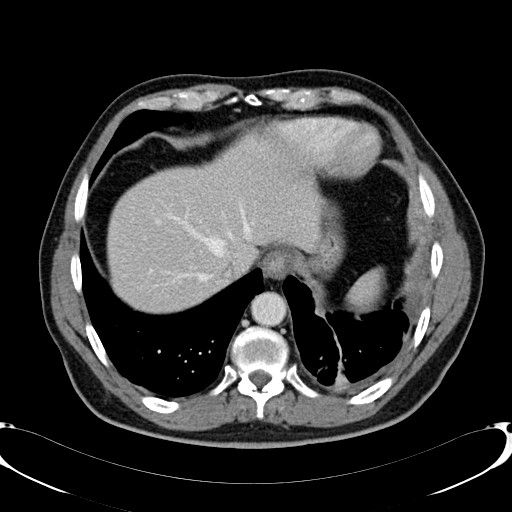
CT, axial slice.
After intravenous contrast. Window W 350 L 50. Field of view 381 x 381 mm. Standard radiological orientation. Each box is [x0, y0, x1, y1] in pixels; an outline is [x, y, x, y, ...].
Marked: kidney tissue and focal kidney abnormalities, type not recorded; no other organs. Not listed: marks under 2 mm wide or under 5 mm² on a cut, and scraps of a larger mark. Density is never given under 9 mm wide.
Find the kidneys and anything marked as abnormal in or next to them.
No kidney is on this slice, which lies roughly 7 cm above the level of the kidneys.